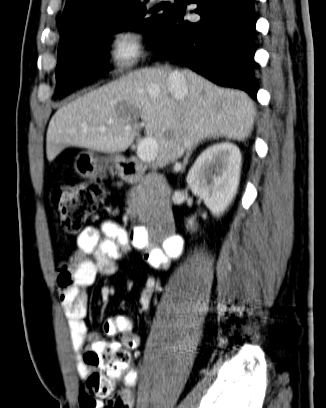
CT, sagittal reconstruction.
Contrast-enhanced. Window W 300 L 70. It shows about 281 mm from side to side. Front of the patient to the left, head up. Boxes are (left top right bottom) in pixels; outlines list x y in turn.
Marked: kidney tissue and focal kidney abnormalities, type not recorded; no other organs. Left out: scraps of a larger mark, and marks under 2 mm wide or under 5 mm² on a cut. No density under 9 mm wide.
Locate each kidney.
Right kidney tissue: (185 139 244 218).
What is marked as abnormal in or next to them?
No focal abnormality is marked in the right kidney on this image.